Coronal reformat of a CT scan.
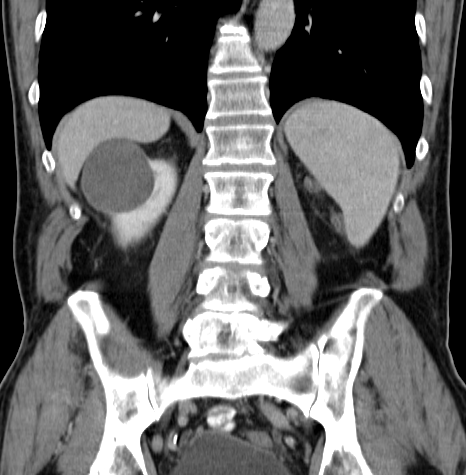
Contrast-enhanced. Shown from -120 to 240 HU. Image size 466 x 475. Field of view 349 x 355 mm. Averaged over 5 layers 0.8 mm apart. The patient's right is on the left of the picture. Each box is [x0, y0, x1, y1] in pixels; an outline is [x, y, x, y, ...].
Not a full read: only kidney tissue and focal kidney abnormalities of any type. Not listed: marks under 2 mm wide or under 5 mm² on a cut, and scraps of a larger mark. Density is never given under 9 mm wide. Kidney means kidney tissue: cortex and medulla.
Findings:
Right kidney tissue: outline [151, 158, 170, 159, 170, 163, 174, 169, 177, 178, 175, 192, 166, 210, 147, 232, 147, 234, 138, 242, 134, 242, 127, 246, 123, 246, 120, 244, 116, 236, 116, 233, 112, 225, 112, 221, 107, 216, 110, 212, 127, 212, 139, 206, 145, 201, 151, 193, 154, 183, 154, 177, 148, 164, 149, 159]. The left kidney is not seen on this cut.
- Focal abnormality of the right kidney, lateral part, 59 mm, outline [110, 138, 129, 138, 132, 140, 136, 140, 139, 147, 149, 157, 148, 163, 154, 175, 152, 192, 146, 201, 139, 207, 126, 213, 103, 213, 91, 205, 82, 190, 82, 164, 87, 156, 99, 143]; attenuation near 35 HU, darker than the nearby kidney tissue (about 150 HU).